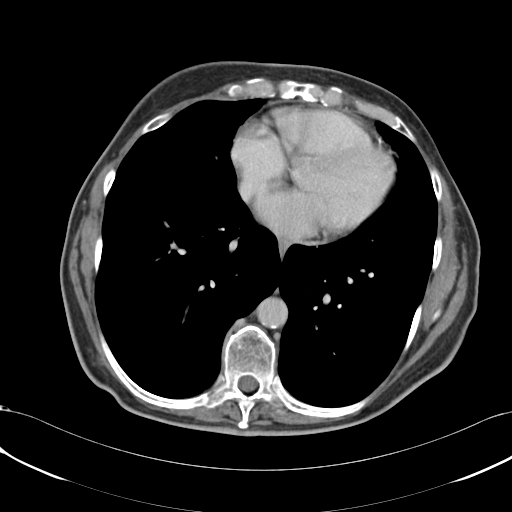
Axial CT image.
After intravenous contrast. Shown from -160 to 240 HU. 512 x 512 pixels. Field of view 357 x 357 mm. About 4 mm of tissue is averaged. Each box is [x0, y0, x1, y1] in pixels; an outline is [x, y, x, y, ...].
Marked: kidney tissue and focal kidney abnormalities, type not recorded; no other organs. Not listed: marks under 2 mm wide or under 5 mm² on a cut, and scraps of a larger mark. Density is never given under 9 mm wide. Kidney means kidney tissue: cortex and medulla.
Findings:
No kidney is on this slice, which lies about 12 cm above the level of the kidneys.